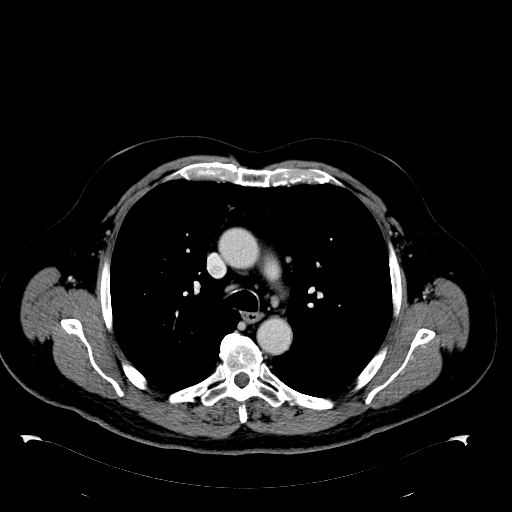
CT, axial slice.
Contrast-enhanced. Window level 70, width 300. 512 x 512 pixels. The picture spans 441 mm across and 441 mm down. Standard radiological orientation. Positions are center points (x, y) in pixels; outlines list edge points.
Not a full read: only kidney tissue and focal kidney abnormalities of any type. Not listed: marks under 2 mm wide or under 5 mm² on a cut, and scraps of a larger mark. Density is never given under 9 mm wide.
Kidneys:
The slice lies above the level of the kidneys, by about 15 cm; no kidney tissue is cut.